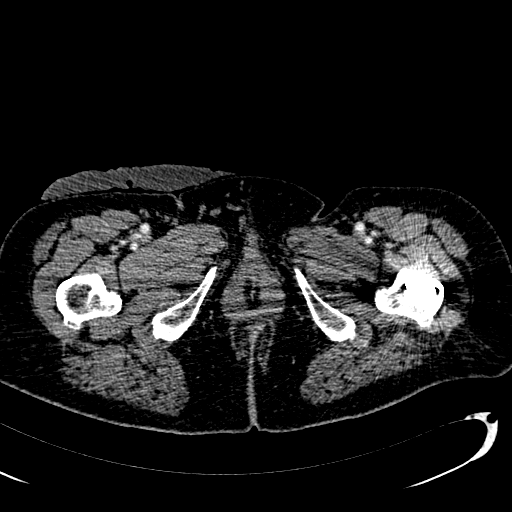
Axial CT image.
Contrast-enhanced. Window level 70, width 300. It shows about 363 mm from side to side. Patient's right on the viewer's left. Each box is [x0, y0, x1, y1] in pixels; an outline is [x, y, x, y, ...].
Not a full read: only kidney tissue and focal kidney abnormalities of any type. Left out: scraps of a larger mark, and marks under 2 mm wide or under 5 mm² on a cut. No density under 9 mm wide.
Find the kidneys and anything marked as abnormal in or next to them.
The slice lies below the level of the kidneys, by roughly 19 cm; no kidney tissue is cut.